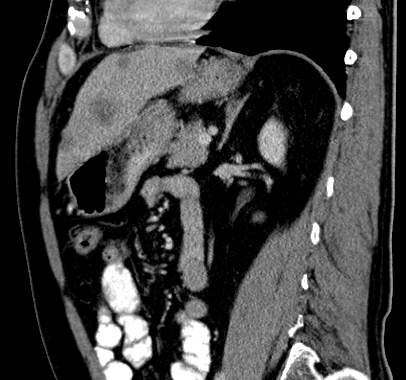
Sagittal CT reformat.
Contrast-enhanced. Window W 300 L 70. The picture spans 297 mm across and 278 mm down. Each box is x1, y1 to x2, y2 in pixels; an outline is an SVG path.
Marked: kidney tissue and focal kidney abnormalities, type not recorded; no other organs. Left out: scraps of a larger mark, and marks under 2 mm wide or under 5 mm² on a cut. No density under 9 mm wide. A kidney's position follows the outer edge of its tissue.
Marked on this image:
Left kidney tissue: outline M270 119H277L282 123L286 130L287 136L286 152L285 162L283 164V167H277L268 163L261 156L259 151L258 138L260 132L267 121Z.
No lesion is recorded in the left kidney on this cut.